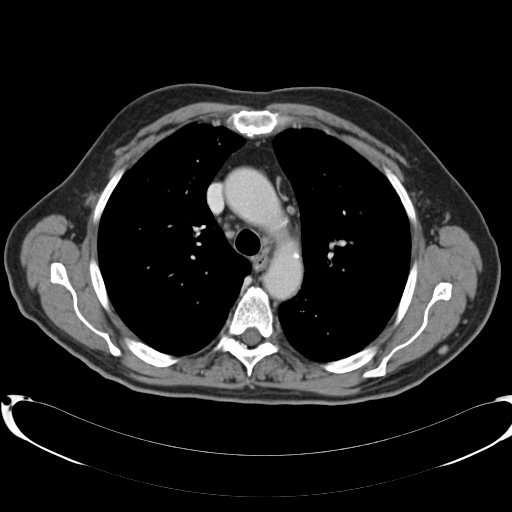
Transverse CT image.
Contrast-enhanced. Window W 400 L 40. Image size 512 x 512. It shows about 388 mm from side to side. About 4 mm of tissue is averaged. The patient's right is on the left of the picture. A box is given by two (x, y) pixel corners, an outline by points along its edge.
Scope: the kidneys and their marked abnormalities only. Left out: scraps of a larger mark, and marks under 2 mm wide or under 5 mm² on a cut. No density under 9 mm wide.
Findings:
No kidney is on this slice, which lies roughly 21 cm above the level of the kidneys.